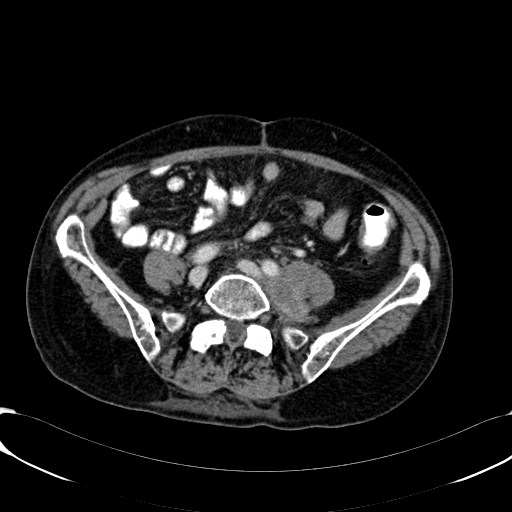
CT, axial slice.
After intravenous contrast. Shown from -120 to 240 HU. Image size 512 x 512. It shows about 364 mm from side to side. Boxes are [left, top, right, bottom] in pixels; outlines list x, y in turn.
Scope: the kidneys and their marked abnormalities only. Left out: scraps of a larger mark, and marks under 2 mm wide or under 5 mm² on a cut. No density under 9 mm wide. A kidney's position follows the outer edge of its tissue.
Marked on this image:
This slice is roughly 3 cm below the level of the kidneys and shows no kidney.